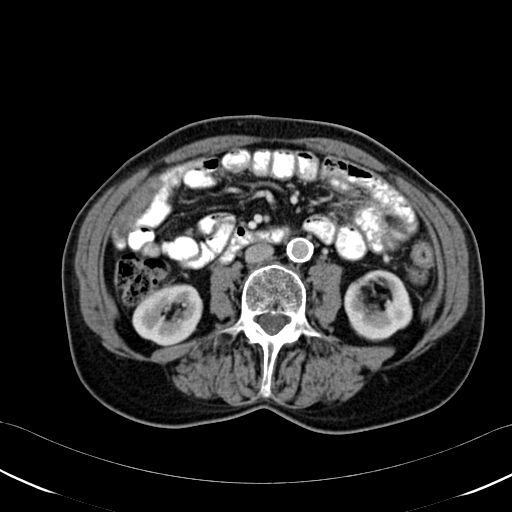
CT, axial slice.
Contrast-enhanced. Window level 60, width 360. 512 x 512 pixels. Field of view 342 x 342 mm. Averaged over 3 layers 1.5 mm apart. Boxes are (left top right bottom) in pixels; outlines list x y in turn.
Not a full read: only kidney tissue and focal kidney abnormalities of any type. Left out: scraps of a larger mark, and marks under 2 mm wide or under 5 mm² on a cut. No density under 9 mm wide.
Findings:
Right kidney (130 282 205 347), cut through its lower pole. Left kidney tissue: (342 267 414 342).
No focal abnormality is marked in either kidney on this image.